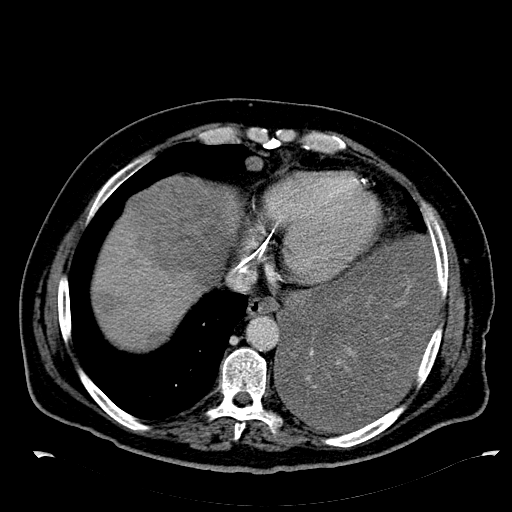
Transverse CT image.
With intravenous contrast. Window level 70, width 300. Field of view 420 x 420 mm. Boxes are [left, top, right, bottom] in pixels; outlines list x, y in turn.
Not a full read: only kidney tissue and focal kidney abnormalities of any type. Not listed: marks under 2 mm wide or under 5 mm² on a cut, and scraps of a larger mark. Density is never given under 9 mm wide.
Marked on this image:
The slice lies above the level of the kidneys, by roughly 9 cm; no kidney tissue is cut.